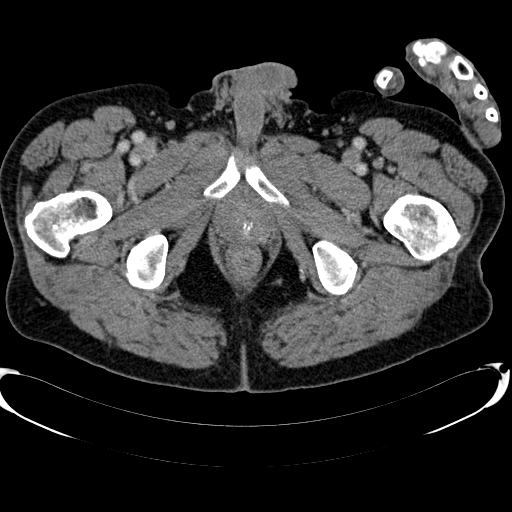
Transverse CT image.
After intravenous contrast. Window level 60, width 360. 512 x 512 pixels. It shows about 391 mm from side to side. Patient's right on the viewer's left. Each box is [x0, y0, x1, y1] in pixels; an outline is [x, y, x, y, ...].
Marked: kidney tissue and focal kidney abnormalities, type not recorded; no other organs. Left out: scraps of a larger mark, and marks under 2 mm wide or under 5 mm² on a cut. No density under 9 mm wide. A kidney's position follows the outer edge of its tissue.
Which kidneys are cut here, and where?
This slice is about 21 cm below the level of the kidneys and shows no kidney.
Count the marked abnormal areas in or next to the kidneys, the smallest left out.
None.